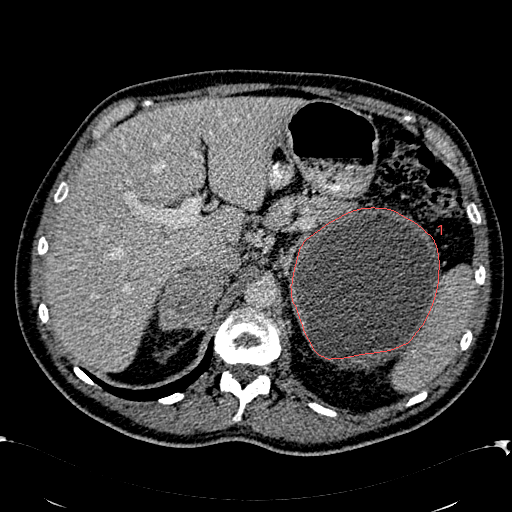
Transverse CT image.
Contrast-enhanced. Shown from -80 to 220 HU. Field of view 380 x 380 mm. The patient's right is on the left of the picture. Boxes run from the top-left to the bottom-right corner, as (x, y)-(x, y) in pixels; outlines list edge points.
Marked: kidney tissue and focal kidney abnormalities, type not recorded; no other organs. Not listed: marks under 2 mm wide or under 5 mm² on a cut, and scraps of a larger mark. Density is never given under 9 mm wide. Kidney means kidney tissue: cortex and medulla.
The right kidney ends at about this level. Left kidney tissue: in two parts, (289, 294)-(307, 331) and outline (407, 342) (408, 344) (389, 362) (381, 368) (376, 370) (358, 369) (350, 365) (335, 362) (329, 358) (343, 357) (365, 352) (386, 350).
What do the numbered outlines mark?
1. The left kidney has a lesion of 12.0 x 10.6 cm, about 15 HU inside.